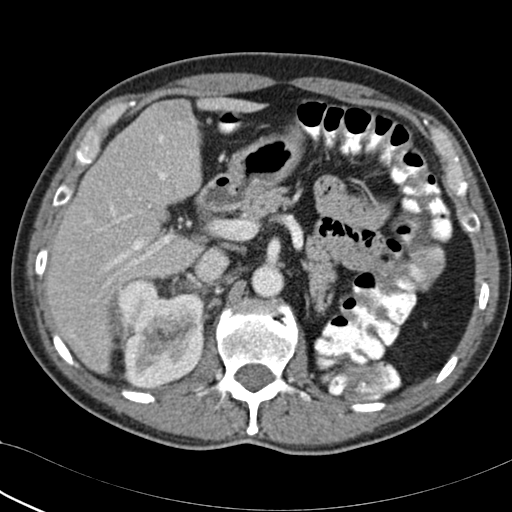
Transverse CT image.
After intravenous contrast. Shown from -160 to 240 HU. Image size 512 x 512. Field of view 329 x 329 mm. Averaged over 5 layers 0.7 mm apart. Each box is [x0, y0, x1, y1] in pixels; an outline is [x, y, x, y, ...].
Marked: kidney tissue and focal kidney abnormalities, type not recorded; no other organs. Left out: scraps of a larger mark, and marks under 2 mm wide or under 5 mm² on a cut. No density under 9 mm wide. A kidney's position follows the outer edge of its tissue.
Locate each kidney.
Right kidney [116, 280, 206, 390]. There is no left kidney.
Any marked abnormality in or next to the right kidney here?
No. No focal abnormality is marked in the right kidney on this image.
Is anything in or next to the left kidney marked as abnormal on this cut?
No.